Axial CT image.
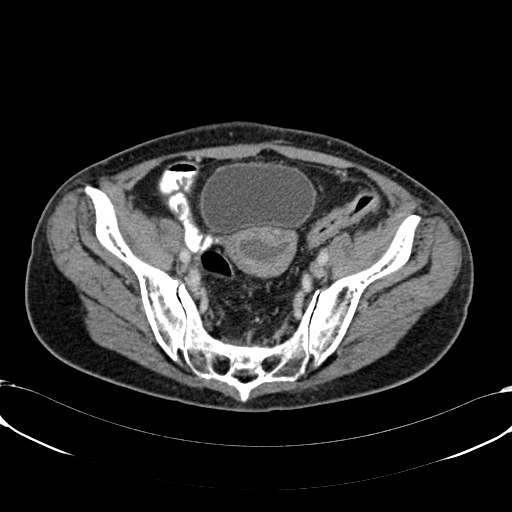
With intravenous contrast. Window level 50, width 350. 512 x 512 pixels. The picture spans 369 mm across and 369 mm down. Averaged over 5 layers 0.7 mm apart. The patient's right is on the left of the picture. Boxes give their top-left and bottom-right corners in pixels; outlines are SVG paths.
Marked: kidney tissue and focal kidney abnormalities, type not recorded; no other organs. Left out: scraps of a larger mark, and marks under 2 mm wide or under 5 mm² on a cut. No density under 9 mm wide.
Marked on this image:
No kidney is on this slice, which lies roughly 10 cm below the level of the kidneys.